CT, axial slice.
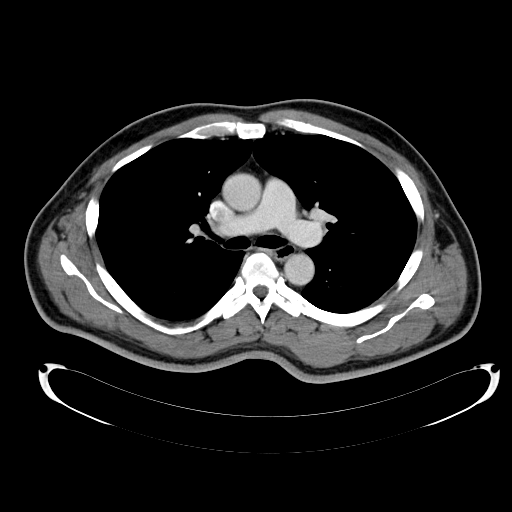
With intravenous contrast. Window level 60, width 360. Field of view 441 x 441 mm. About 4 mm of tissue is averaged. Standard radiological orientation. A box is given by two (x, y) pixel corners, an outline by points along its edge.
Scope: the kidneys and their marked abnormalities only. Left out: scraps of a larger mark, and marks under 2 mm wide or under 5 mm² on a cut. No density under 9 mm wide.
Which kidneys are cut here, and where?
The slice lies above the level of the kidneys, by about 15 cm; no kidney tissue is cut.
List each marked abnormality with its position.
None.